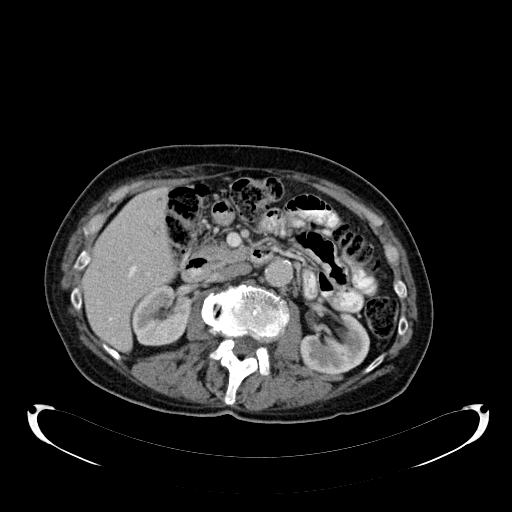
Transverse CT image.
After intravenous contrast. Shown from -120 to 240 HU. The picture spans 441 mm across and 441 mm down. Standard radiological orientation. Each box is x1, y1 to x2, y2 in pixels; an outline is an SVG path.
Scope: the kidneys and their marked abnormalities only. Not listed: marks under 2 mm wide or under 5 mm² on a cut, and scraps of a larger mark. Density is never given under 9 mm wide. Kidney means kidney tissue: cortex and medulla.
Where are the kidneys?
Right kidney tissue: x1=131 y1=284 x2=193 y2=348. Left kidney tissue: x1=299 y1=313 x2=372 y2=377, at the level of its middle third.
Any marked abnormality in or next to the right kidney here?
None to list on this cut.
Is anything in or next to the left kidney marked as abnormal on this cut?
None to list on this cut.